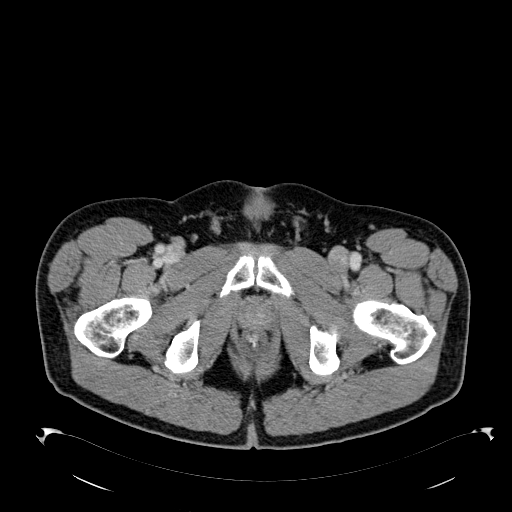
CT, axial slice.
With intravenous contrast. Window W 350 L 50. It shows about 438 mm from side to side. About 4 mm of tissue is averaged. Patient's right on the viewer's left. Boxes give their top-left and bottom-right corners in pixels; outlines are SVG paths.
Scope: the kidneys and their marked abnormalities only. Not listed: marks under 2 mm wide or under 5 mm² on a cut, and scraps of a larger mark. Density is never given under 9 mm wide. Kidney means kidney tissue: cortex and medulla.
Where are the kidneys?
The slice lies below the level of the kidneys, by roughly 19 cm; no kidney tissue is cut.
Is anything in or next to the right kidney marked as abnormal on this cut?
No.
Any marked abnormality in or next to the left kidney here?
No.